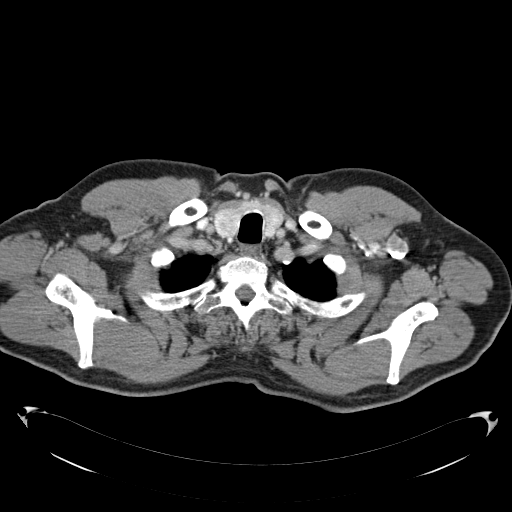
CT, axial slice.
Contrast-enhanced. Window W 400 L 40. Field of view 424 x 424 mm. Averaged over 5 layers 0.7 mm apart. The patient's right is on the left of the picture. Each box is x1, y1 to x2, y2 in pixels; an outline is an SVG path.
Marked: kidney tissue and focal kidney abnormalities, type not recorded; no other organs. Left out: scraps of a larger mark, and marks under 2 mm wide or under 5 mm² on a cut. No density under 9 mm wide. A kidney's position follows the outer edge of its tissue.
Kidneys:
This slice is about 27 cm above the level of the kidney and shows no kidney.